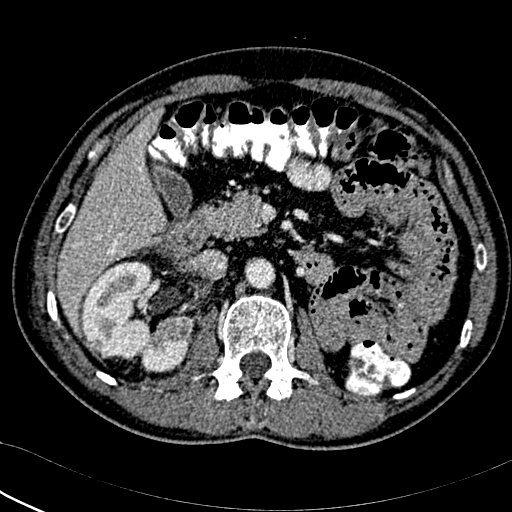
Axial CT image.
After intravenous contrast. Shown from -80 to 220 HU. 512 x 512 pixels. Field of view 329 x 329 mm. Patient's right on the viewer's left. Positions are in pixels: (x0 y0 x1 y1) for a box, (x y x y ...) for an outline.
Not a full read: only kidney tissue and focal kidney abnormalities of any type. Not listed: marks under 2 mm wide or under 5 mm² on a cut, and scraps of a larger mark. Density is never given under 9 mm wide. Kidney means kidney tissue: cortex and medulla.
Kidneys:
Right kidney tissue: outline (124 263 145 264 148 271 150 269 150 279 147 280 145 287 126 308 125 310 129 321 132 324 148 325 149 329 152 331 155 330 157 336 160 338 176 339 181 336 190 334 188 348 178 365 173 369 151 369 141 362 139 357 141 356 140 356 134 355 132 357 123 357 121 355 102 354 105 352 99 350 99 345 101 344 101 343 98 340 95 342 89 341 85 329 83 332 83 306 84 309 85 302 87 300 91 286 100 276 103 275 109 269 118 264), cut through its mid portion. The left renal fossa holds no kidney.
[{"finding": "lesion", "kidney": "right", "site": "posterolateral part", "size": "9 by 8 mm", "location": "(86 339 102 352)"},
{"finding": "lesion", "kidney": "right", "site": "medial part", "size": "23 by 14 mm", "density": "about 80 HU inside, darker than the nearby kidney tissue (about 120 HU)", "location": "outline (184 316 191 324 191 333 189 335 182 336 177 339 157 337 155 329 163 320 169 318 178 318)"}]